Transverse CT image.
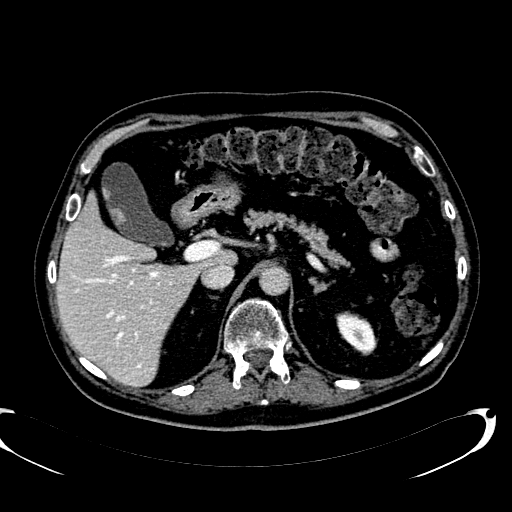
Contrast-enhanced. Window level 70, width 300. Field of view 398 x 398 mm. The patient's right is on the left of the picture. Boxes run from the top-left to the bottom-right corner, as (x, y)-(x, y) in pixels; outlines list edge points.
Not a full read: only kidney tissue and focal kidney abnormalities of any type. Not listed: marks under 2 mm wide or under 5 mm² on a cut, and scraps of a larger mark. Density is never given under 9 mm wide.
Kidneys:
This cut lies at the very end of the right kidney. Left kidney tissue: (335, 310)-(378, 357), cut through its upper third.
No focal abnormality is recorded in the left kidney on this cut.